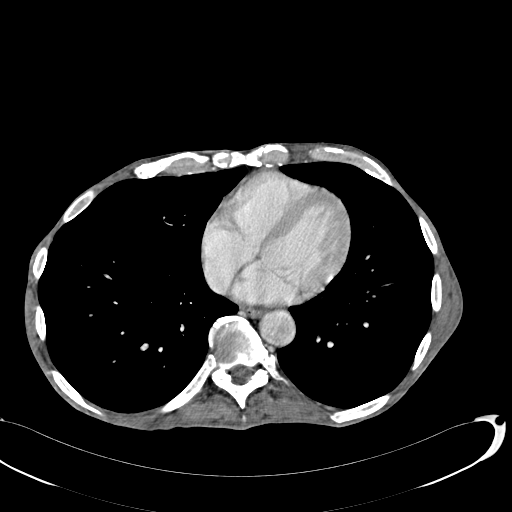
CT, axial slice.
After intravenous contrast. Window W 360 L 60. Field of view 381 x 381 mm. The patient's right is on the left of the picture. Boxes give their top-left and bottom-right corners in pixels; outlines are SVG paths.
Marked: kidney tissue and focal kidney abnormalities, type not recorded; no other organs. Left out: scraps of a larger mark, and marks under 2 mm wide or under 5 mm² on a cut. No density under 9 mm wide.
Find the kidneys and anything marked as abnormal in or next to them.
No kidney is on this slice, which lies about 13 cm above the level of the kidney.